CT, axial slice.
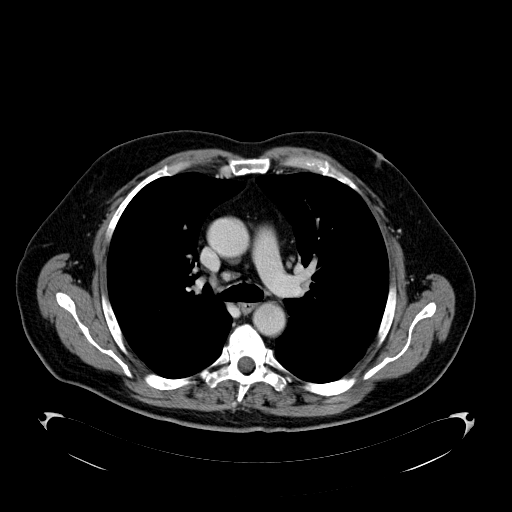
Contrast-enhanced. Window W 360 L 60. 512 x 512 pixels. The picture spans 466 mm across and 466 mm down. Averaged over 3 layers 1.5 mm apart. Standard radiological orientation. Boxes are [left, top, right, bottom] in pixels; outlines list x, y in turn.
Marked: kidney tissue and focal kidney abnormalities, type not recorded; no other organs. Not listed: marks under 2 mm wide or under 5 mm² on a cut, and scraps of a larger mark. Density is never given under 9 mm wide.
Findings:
This slice is about 21 cm above the level of the kidneys and shows no kidney.